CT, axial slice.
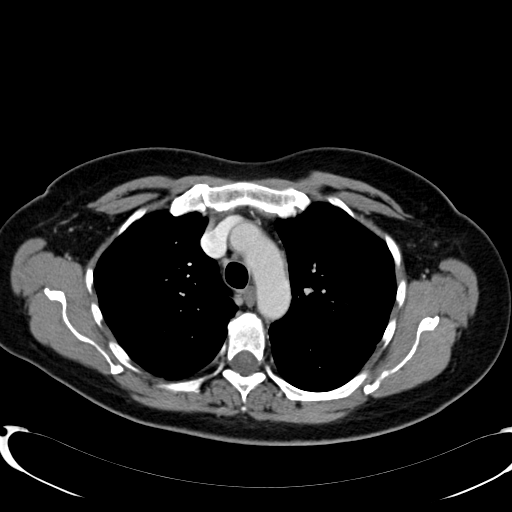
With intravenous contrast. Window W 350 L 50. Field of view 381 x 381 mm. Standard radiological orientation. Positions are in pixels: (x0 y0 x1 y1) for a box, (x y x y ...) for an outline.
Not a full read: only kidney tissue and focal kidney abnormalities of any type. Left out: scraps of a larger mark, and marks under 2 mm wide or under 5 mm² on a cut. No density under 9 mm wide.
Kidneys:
This slice is roughly 19 cm above the level of the kidneys and shows no kidney.